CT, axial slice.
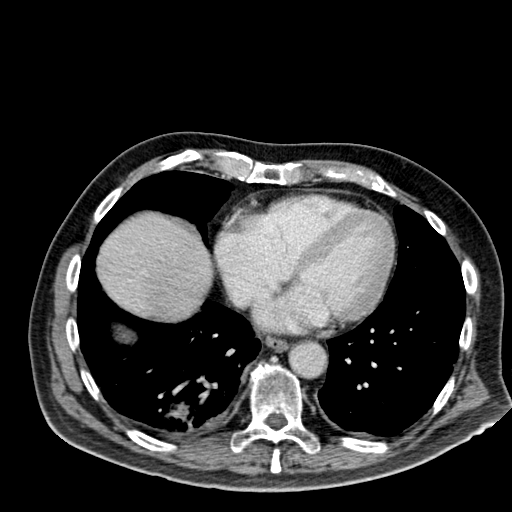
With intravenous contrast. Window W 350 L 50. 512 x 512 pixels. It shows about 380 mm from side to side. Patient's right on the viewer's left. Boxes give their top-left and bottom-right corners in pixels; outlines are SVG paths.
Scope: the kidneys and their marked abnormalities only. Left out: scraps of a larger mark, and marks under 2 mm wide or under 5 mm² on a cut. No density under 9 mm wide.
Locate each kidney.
The slice lies above the level of the kidney, by about 9 cm; no kidney tissue is cut.
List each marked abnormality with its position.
None.